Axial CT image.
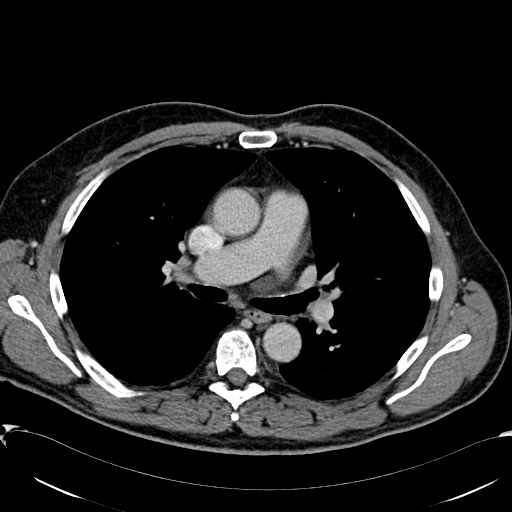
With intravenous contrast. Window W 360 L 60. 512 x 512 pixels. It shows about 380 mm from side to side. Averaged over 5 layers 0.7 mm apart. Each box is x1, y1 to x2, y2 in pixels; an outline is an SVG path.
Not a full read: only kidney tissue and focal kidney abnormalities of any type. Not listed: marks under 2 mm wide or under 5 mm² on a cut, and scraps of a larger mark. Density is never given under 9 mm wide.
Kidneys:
This slice is about 17 cm above the level of the kidney and shows no kidney.